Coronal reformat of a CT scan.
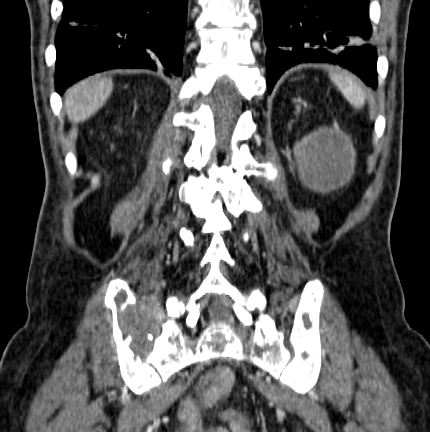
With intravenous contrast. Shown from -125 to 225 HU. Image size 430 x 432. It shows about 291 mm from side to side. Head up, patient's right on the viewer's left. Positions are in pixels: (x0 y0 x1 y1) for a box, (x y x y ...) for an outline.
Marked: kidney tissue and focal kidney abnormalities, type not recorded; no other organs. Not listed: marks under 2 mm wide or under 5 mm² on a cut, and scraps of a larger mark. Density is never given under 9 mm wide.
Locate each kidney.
The right kidney is not seen on this cut. No left kidney tissue is outlined on this cut, only the abnormality.
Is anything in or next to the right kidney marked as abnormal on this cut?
No.
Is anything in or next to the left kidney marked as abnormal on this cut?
Yes. The left kidney has an abnormality of 4.5 x 4.3 cm, outline (323 128 336 128 347 133 351 139 349 140 353 142 355 146 354 156 356 164 353 167 354 172 344 186 339 186 330 193 319 193 314 188 308 188 299 179 297 173 299 171 298 165 296 163 296 159 293 156 295 150 294 147 297 144 297 142 299 142 303 137 311 135 313 133 312 131 318 131); about 35 HU inside.